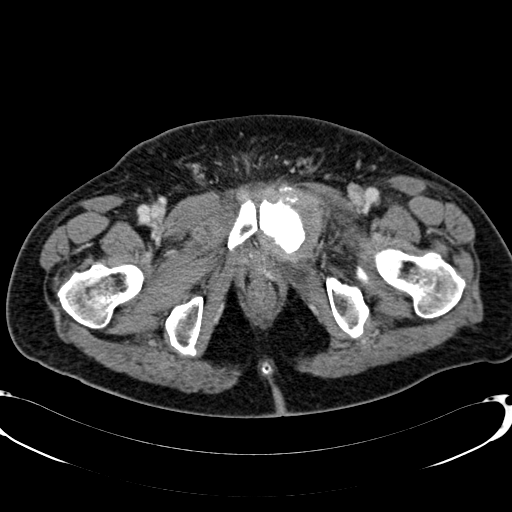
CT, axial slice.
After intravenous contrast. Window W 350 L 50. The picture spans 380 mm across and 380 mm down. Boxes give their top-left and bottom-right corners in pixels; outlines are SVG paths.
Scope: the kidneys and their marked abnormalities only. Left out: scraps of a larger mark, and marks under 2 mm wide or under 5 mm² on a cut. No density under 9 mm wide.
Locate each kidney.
The slice lies below the level of the kidneys, by roughly 20 cm; no kidney tissue is cut.
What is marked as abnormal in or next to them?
None.